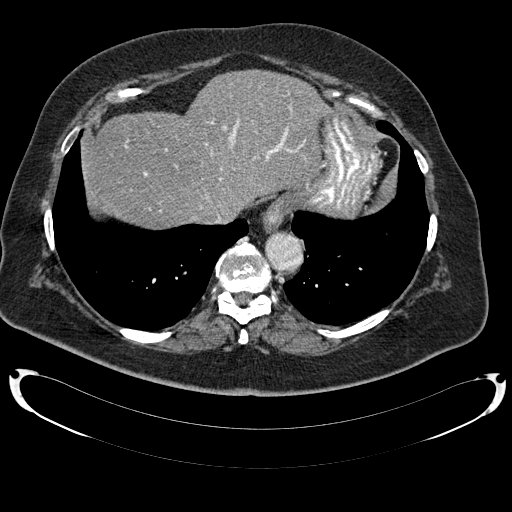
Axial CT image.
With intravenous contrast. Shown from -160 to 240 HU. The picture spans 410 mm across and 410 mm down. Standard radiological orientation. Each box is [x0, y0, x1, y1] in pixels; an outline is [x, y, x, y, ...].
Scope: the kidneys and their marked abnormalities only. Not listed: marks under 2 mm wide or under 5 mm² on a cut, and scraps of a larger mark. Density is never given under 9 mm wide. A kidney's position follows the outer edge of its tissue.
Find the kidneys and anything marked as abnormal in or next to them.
This slice is about 9 cm above the level of the kidney and shows no kidney.